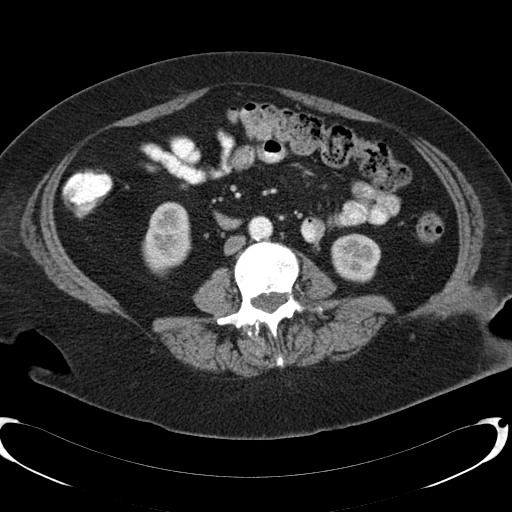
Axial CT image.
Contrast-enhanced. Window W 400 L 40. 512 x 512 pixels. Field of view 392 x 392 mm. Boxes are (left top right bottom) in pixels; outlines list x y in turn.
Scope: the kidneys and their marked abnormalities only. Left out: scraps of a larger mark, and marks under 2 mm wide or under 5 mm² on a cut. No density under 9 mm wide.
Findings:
Right kidney (140 201 192 274). Left kidney tissue: (330 232 382 284), cut through its lower pole.
No lesion is recorded in either kidney on this cut.